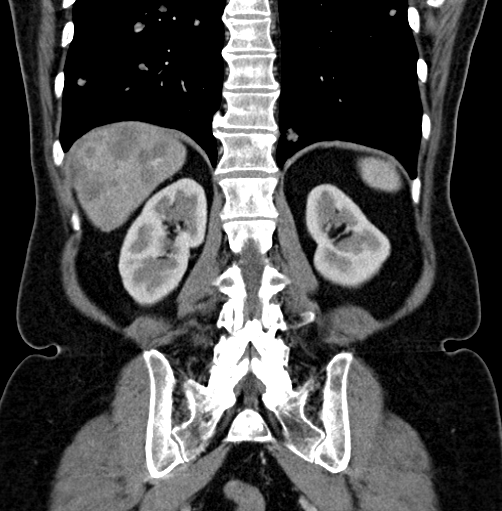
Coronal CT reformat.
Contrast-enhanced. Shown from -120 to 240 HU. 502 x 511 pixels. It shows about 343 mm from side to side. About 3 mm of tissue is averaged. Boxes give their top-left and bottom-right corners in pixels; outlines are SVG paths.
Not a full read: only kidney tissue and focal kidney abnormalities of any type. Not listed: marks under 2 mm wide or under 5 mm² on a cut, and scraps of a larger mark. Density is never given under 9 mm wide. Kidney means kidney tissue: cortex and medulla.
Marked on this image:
Right kidney tissue: outline M183 178H190L200 184L205 193L208 205V216L204 234V241L201 245L193 248L190 251L189 260L185 271L177 285L169 294L163 300L144 306L139 304L127 292L124 285L119 270L118 259L121 246L127 232L140 214L145 204L159 191Z. Left kidney tissue: outline M321 184H331L336 186L356 203L367 216L369 221L383 232L391 244V249L383 264L368 279L361 282L358 285L339 284L332 282L328 278L323 276L315 267L314 256L318 245L308 232L306 204L310 192L315 187Z.
No focal lesion is recorded in either kidney on this cut.